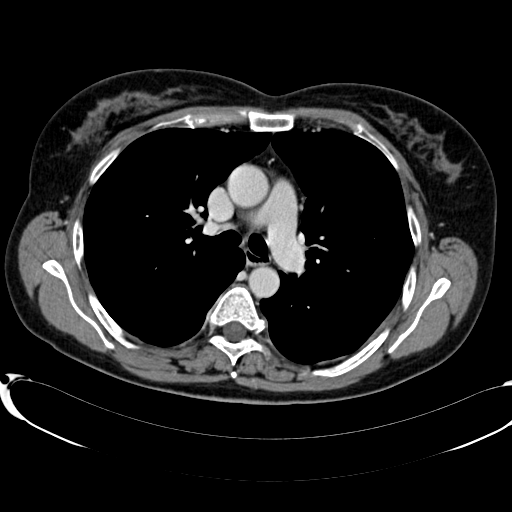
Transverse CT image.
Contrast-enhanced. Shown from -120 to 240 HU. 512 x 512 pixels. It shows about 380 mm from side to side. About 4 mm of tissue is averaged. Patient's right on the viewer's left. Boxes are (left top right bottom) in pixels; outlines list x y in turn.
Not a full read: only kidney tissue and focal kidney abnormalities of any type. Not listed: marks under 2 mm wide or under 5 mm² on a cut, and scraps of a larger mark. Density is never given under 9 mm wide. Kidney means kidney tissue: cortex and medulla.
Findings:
The slice lies above the level of the kidneys, by roughly 19 cm; no kidney tissue is cut.